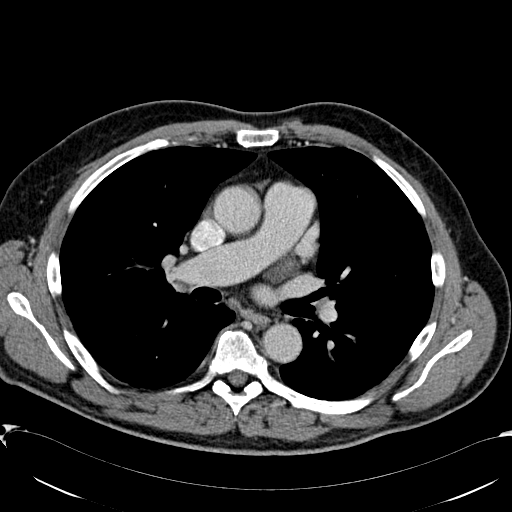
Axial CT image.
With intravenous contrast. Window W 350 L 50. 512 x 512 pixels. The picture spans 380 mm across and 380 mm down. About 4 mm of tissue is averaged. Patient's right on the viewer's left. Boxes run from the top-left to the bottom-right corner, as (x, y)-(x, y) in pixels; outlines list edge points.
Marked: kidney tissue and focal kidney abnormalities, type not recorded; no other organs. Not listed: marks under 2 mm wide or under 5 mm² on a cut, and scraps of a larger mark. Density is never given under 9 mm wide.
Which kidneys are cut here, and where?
This slice is about 16 cm above the level of the kidney and shows no kidney.
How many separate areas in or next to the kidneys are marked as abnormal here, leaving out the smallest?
None.